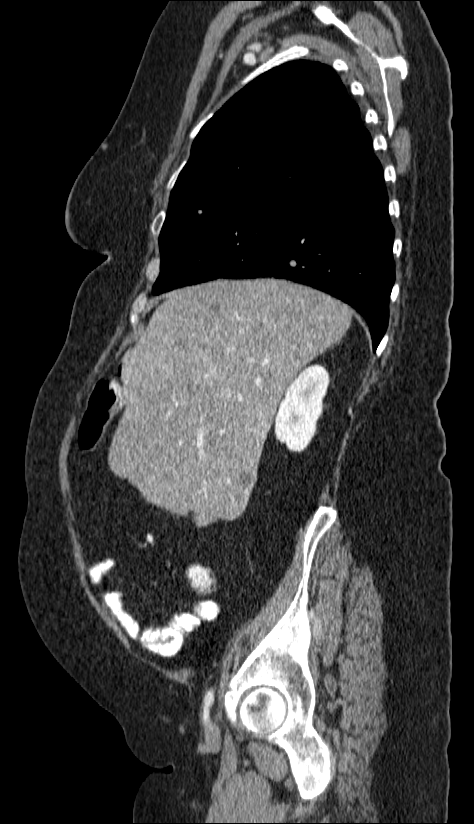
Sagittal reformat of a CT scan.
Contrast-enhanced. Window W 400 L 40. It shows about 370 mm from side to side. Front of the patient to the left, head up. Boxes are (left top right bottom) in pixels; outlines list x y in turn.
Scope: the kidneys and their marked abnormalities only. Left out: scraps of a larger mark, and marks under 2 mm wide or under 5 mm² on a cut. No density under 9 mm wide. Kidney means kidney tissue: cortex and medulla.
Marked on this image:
Right kidney tissue: outline (310 367 323 367 329 375 329 386 326 389 323 408 321 410 319 418 316 420 315 432 311 440 303 449 289 449 283 442 279 441 276 435 276 417 287 394 289 386 296 381 296 379 303 371).
No abnormality is recorded in the right kidney on this cut.